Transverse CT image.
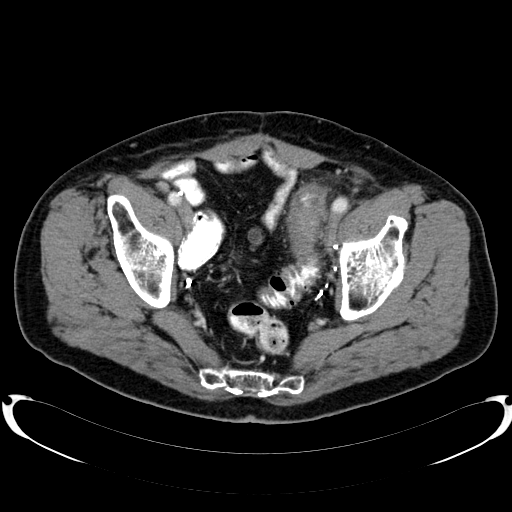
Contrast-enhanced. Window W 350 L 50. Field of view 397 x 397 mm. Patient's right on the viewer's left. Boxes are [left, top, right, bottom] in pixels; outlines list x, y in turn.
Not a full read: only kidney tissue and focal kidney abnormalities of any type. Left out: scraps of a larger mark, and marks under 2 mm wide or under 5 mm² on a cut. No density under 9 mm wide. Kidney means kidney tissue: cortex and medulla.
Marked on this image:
No kidney is on this slice, which lies about 13 cm below the level of the kidneys.